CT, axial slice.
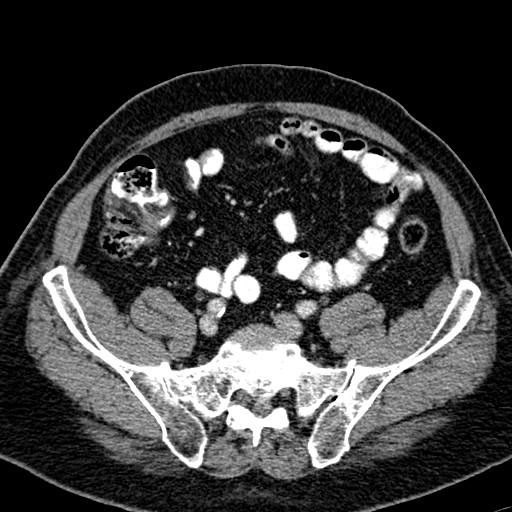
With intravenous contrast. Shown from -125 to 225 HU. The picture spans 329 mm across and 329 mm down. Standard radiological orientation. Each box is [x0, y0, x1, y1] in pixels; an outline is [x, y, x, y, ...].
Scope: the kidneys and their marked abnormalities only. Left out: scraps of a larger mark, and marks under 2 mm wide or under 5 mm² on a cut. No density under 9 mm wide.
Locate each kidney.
No kidney is on this slice, which lies about 6 cm below the level of the kidneys.
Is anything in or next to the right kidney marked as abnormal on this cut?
No.
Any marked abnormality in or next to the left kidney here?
No.